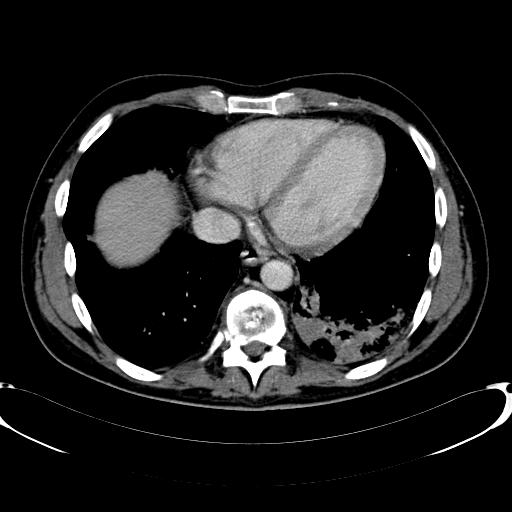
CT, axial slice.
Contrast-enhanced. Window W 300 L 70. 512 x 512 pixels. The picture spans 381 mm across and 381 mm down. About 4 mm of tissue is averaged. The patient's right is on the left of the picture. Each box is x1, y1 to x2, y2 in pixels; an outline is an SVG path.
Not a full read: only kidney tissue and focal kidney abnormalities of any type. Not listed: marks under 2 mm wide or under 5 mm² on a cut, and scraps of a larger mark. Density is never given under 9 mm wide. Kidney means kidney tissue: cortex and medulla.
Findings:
This slice is roughly 6 cm above the level of the kidneys and shows no kidney.